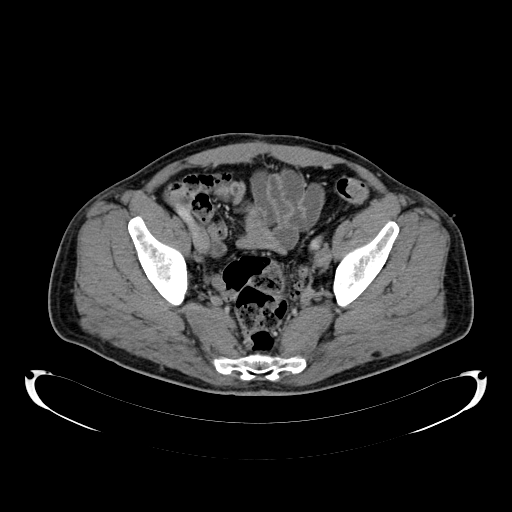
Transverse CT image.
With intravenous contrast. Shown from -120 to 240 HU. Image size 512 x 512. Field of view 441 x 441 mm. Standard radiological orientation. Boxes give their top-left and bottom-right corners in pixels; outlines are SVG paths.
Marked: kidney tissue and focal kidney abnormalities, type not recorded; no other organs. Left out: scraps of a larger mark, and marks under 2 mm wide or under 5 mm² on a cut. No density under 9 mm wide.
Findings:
No kidney is on this slice, which lies about 10 cm below the level of the kidneys.